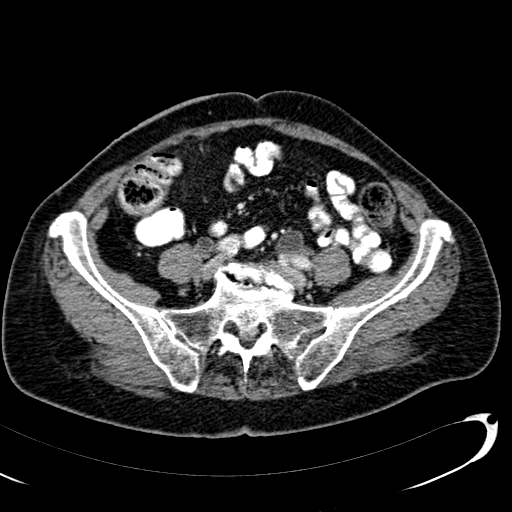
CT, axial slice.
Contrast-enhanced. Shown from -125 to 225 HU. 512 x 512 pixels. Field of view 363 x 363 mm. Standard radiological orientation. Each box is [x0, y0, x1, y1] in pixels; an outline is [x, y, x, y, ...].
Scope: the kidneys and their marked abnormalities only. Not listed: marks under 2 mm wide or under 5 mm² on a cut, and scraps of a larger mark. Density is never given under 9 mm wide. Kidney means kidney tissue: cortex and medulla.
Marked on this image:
No kidney is on this slice, which lies roughly 4 cm below the level of the kidneys.